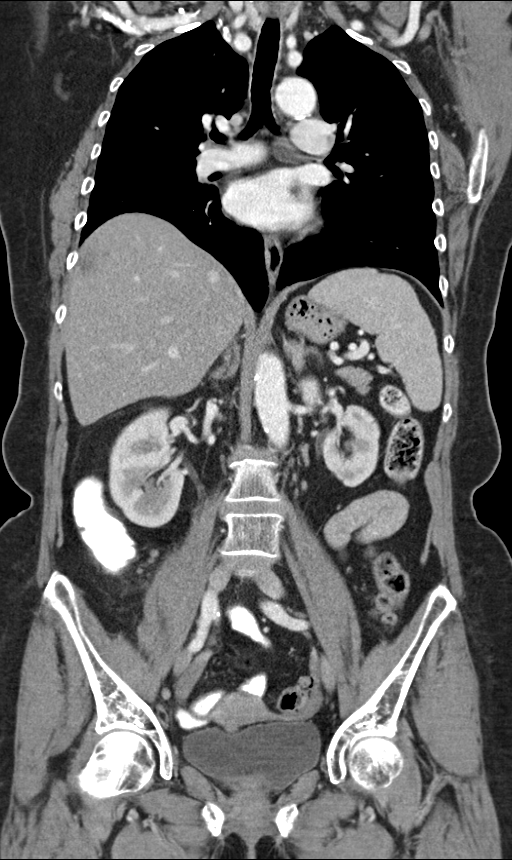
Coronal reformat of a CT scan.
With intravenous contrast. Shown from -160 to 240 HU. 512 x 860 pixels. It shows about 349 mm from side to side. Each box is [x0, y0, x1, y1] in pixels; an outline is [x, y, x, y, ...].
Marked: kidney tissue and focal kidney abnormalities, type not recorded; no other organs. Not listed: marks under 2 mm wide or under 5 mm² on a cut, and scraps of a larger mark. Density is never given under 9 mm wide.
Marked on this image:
Right kidney tissue: outline [154, 410, 165, 410, 167, 412, 166, 424, 171, 439, 170, 462, 172, 464, 177, 465, 183, 471, 184, 475, 183, 489, 180, 496, 178, 508, 173, 517, 162, 527, 146, 528, 131, 521, 113, 499, 110, 490, 110, 458, 113, 447, 120, 434, 132, 422, 142, 415]. Left kidney tissue: in two parts, outline [304, 381, 315, 381, 319, 387, 320, 397, 318, 402, 313, 408, 307, 407, 302, 396, 301, 384] and outline [350, 406, 360, 406, 366, 410, 374, 418, 380, 432, 380, 437, 378, 440, 378, 457, 376, 468, 366, 480, 354, 488, 346, 486, 327, 467, 323, 456, 324, 440, 342, 420, 343, 416].
No lesion is recorded in either kidney on this cut.